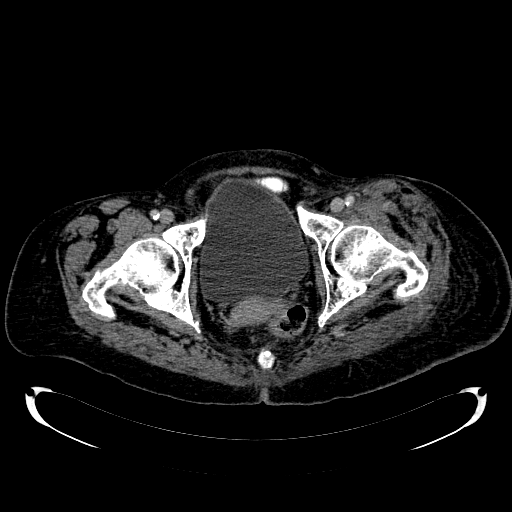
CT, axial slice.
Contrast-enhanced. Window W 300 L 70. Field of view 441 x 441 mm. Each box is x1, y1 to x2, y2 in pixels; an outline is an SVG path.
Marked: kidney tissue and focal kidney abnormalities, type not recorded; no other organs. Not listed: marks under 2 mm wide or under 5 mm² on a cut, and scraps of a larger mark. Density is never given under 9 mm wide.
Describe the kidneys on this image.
This slice is about 12 cm below the level of the kidneys and shows no kidney.